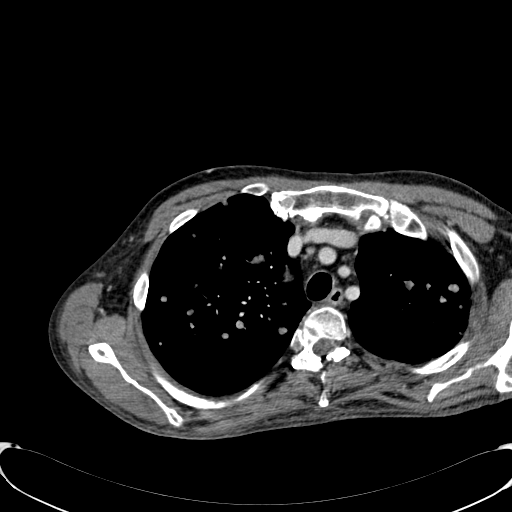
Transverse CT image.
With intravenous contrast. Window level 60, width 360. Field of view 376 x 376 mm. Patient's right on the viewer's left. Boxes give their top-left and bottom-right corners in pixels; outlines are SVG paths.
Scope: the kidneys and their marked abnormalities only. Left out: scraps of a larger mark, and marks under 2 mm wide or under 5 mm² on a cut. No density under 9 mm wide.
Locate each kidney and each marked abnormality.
No kidney is on this slice, which lies about 21 cm above the level of the kidneys.